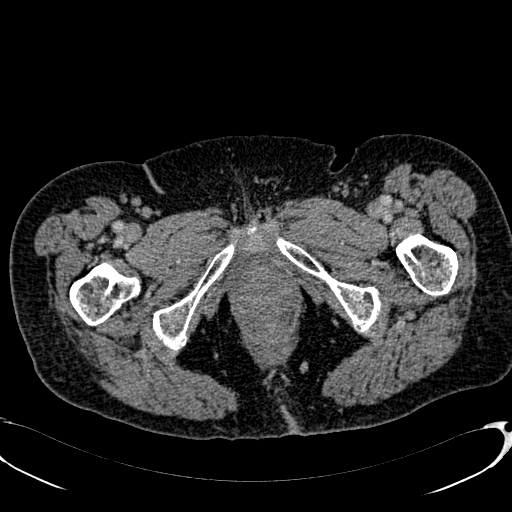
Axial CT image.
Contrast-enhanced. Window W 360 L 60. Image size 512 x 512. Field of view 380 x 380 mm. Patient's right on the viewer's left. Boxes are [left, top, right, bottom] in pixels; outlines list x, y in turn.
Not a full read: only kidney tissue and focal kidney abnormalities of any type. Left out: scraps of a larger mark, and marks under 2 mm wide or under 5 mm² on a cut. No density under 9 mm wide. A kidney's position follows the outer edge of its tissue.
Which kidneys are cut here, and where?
No kidney is on this slice, which lies roughly 17 cm below the level of the kidneys.
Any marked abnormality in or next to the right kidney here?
No.
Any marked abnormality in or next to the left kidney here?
No.